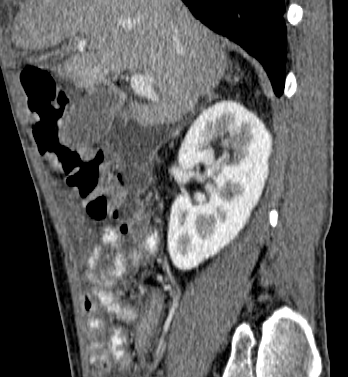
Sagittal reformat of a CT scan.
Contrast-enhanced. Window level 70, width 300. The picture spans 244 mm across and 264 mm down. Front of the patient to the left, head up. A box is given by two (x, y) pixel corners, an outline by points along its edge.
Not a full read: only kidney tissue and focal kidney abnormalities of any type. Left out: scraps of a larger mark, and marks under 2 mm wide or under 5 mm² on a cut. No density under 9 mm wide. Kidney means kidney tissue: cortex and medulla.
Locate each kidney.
Right kidney (166, 96)-(273, 274).
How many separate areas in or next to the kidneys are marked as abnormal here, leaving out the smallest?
None.
The right kidney shows no marked lesion here.